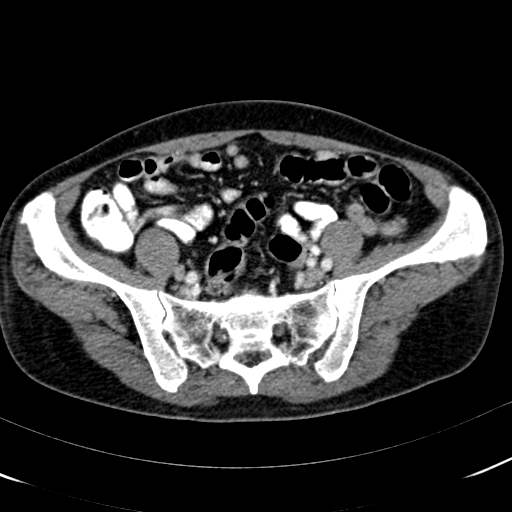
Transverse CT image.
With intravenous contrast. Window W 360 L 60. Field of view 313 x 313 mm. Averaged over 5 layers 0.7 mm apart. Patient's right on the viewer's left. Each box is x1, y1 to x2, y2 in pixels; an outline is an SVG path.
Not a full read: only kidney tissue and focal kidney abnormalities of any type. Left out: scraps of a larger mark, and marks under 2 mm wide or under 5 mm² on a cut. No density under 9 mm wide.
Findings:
This slice is about 9 cm below the level of the kidneys and shows no kidney.